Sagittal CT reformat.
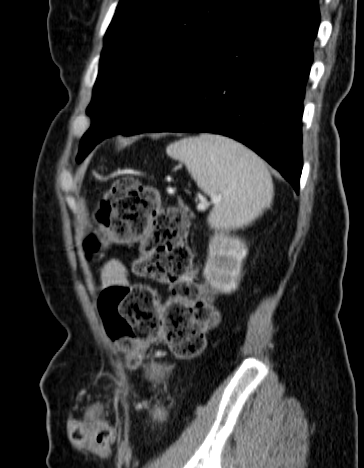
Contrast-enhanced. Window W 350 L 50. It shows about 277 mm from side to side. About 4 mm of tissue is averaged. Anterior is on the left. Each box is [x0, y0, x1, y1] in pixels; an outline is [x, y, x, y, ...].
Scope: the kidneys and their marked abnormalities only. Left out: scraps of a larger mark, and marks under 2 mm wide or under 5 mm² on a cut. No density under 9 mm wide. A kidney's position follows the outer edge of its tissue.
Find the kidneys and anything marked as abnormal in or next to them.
Left kidney tissue: [202, 234, 249, 296].
No focal abnormality is marked in the left kidney on this image.